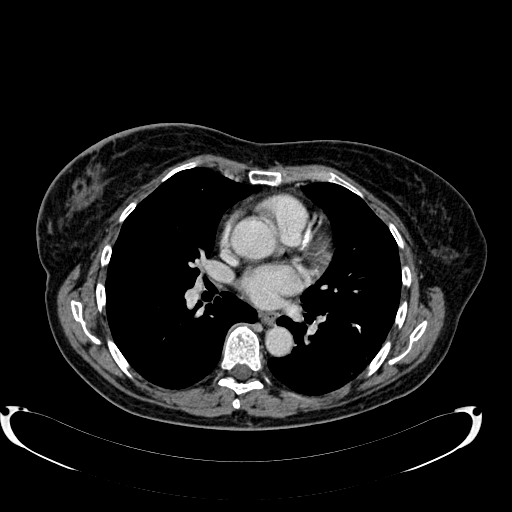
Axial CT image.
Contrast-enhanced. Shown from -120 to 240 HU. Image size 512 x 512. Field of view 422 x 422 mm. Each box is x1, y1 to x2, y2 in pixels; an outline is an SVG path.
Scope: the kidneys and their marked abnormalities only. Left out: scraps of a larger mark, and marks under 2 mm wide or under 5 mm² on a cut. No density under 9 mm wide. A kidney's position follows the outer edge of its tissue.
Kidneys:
No kidney is on this slice, which lies roughly 11 cm above the level of the kidneys.